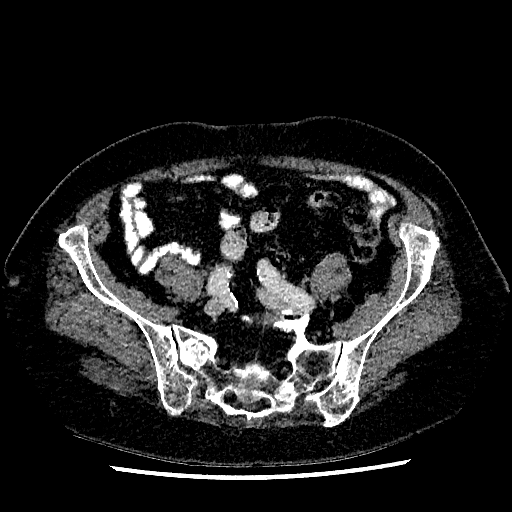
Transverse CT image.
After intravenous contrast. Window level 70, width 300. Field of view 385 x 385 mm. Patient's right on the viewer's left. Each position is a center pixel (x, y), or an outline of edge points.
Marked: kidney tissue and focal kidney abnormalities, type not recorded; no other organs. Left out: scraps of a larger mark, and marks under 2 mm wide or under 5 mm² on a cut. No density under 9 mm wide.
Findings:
The slice lies below the level of the kidneys, by about 8 cm; no kidney tissue is cut.